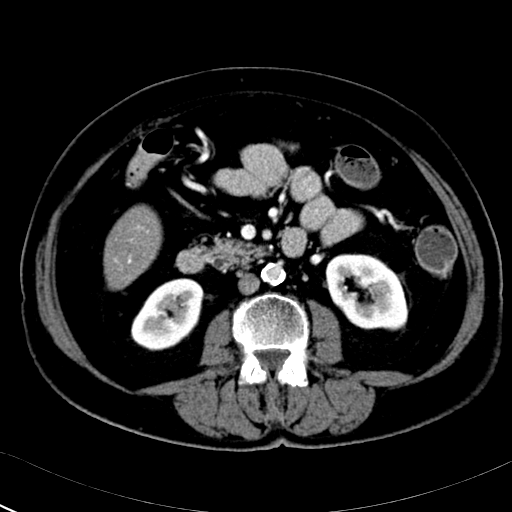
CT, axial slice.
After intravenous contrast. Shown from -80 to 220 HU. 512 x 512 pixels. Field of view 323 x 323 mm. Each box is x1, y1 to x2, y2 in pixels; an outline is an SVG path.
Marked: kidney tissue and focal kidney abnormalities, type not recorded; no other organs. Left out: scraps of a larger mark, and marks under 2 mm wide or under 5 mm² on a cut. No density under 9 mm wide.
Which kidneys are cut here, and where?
Right kidney x1=130 y1=277 x2=205 y2=351, at the level of its lower pole. Left kidney x1=324 y1=253 x2=409 y2=331.
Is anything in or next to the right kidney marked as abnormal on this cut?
No. No abnormality is recorded in the right kidney on this cut.
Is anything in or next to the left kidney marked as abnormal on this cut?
No. No abnormality is recorded in the left kidney on this cut.